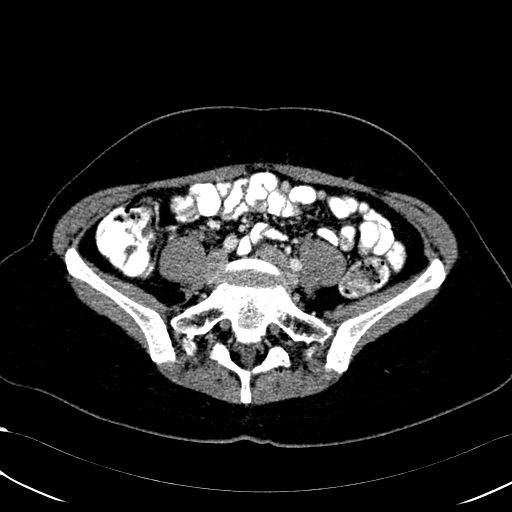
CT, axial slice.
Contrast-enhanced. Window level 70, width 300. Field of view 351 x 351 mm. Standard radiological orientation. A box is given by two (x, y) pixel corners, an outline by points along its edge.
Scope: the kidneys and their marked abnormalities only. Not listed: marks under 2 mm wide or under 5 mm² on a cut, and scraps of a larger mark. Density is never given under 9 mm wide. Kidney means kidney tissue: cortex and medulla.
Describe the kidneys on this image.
This slice is roughly 6 cm below the level of the kidneys and shows no kidney.